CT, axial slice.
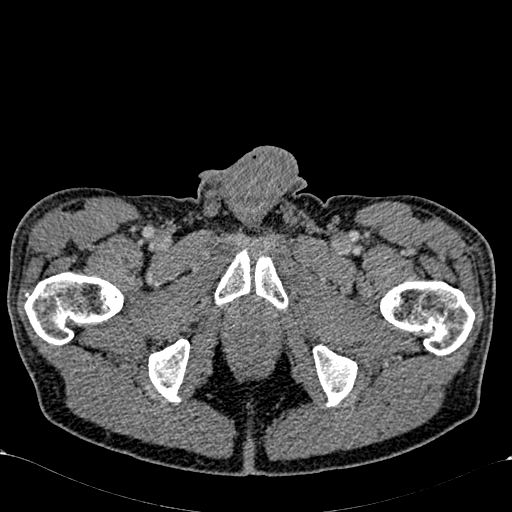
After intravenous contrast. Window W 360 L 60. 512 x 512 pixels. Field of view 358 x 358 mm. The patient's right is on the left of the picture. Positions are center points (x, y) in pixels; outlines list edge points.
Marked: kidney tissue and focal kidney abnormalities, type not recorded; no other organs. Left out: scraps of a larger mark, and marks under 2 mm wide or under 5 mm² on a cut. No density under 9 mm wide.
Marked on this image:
The slice lies below the level of the kidney, by about 21 cm; no kidney tissue is cut.